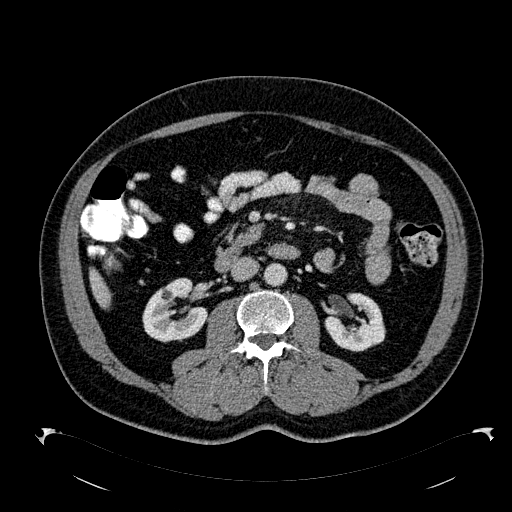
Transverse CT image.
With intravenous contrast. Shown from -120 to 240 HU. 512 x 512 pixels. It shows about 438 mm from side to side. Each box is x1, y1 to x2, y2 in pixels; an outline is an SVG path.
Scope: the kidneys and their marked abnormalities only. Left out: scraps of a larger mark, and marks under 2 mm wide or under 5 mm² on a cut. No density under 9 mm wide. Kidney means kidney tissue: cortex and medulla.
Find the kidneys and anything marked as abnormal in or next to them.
Right kidney tissue: outline M179 278H188L191 281V290L186 296L176 297L171 302L167 308L169 317L175 320H182L192 308H205V322L201 330L193 336L183 339L160 341L145 332L143 322L145 305L152 295L161 290V298L164 300H169L173 294L166 286Z, at the level of its mid portion. The left renal parenchyma is at x1=323 y1=291 x2=387 y2=352; the slice crosses its mid portion.
The right kidney has an abnormality of 12 by 11 mm, anterior part, at x1=159 y1=286 x2=174 y2=301; about 10 HU inside, hypodense to the adjacent parenchyma (145 HU).
The left kidney shows no marked abnormality here.